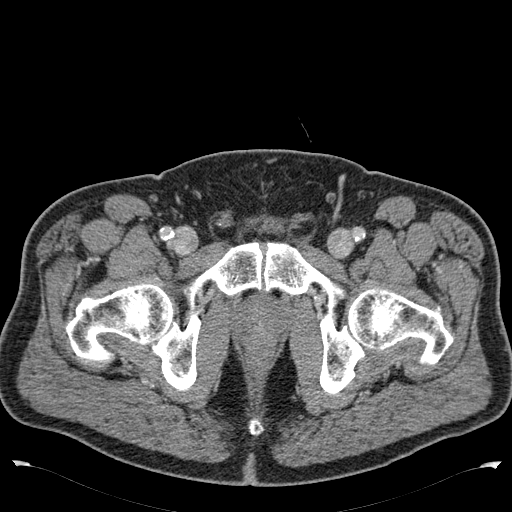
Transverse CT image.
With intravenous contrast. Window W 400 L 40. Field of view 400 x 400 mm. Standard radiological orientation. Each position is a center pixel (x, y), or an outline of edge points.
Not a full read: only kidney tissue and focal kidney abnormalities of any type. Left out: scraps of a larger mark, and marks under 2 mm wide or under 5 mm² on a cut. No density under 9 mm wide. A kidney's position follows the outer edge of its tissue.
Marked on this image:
This slice is about 20 cm below the level of the kidneys and shows no kidney.